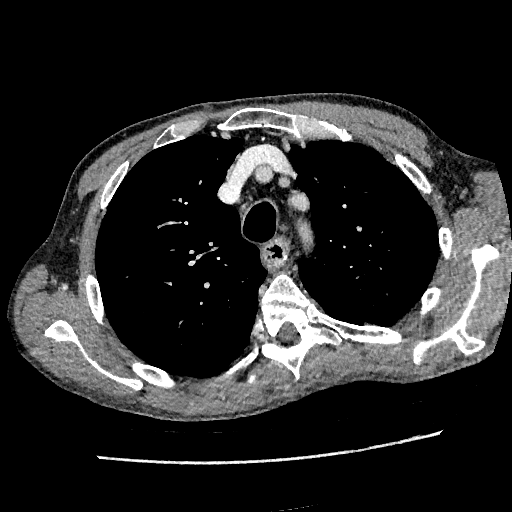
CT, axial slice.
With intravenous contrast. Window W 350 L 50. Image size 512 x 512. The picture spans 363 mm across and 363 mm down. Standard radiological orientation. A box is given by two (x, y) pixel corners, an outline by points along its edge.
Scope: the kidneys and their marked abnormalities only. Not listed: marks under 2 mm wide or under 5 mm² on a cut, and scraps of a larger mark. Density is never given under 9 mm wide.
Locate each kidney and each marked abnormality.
This slice is roughly 16 cm above the level of the kidneys and shows no kidney.